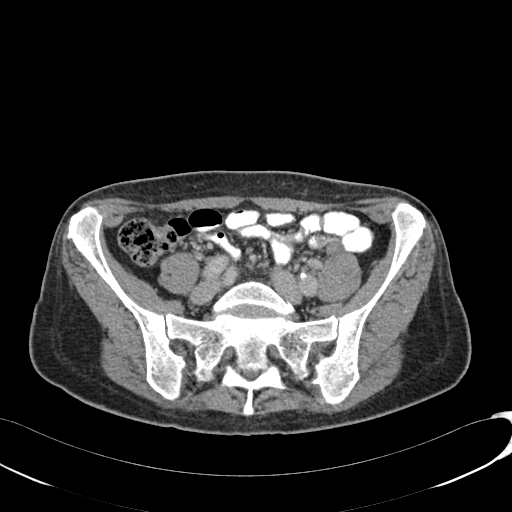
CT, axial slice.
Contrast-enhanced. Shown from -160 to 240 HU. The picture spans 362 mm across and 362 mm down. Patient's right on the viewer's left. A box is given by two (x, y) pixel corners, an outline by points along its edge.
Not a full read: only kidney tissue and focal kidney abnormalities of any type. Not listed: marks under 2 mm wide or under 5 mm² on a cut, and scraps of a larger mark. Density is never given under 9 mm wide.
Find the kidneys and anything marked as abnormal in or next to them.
The slice lies below the level of the kidneys, by about 8 cm; no kidney tissue is cut.